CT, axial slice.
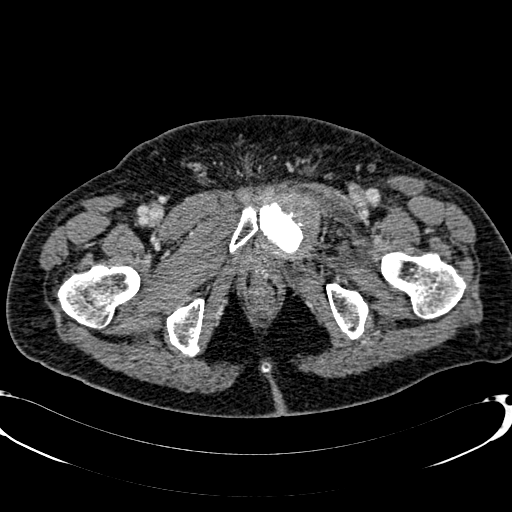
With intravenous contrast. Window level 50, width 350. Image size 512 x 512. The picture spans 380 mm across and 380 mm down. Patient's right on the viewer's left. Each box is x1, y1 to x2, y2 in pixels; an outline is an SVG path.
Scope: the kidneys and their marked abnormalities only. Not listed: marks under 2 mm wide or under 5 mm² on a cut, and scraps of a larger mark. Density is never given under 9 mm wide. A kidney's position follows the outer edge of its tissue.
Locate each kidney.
No kidney is on this slice, which lies roughly 21 cm below the level of the kidneys.
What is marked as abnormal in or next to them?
None.